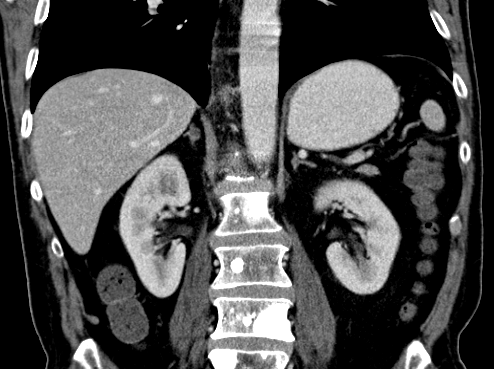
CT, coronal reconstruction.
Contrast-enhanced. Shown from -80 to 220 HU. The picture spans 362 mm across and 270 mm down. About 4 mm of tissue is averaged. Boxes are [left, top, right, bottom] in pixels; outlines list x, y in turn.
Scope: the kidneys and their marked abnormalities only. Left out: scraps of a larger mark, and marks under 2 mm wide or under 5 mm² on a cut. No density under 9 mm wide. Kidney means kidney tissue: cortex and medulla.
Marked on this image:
Right kidney tissue: [118, 153, 193, 300]. The left renal parenchyma is at [312, 179, 403, 296].
No focal abnormality is marked in either kidney on this image.